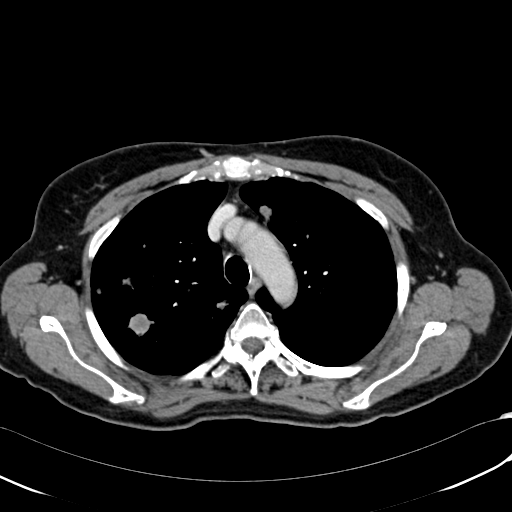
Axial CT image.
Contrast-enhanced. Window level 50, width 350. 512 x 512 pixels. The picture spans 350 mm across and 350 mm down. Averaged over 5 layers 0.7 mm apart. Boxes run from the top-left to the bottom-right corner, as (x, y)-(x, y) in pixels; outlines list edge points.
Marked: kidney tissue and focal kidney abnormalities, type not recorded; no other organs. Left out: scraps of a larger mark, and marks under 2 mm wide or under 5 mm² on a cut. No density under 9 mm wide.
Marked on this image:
The slice lies above the level of the kidneys, by about 20 cm; no kidney tissue is cut.